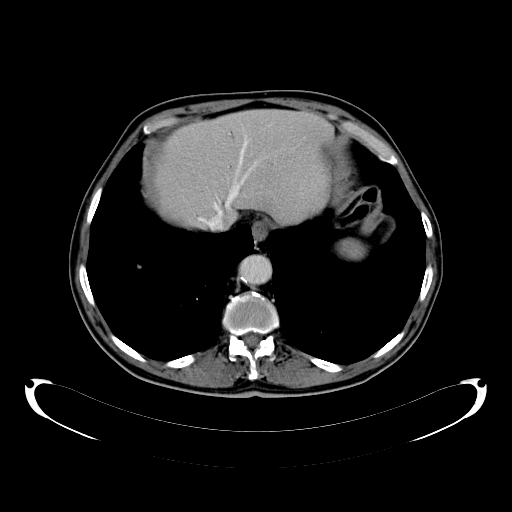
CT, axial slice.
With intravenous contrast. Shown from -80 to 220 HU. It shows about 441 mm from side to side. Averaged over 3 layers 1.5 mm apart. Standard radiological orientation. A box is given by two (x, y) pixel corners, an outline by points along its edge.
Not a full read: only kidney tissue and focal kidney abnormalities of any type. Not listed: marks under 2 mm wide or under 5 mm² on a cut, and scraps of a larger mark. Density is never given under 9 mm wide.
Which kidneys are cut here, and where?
No kidney is on this slice, which lies roughly 3 cm above the level of the kidneys.
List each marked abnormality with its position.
None.